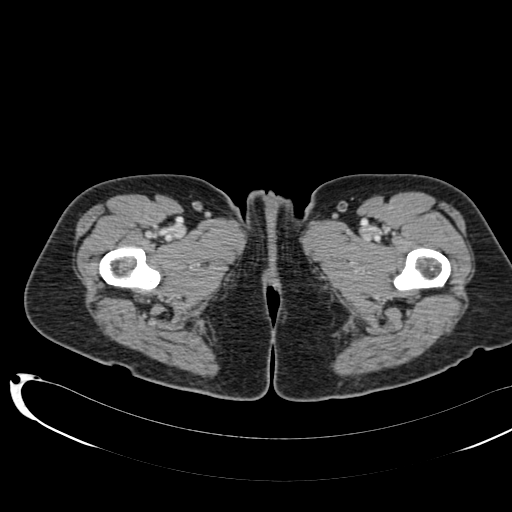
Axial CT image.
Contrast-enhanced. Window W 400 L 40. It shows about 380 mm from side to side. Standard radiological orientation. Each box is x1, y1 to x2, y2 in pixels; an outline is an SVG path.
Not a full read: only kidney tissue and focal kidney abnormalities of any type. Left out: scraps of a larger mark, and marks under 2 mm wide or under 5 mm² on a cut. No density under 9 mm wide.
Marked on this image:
The slice lies below the level of the kidneys, by roughly 23 cm; no kidney tissue is cut.